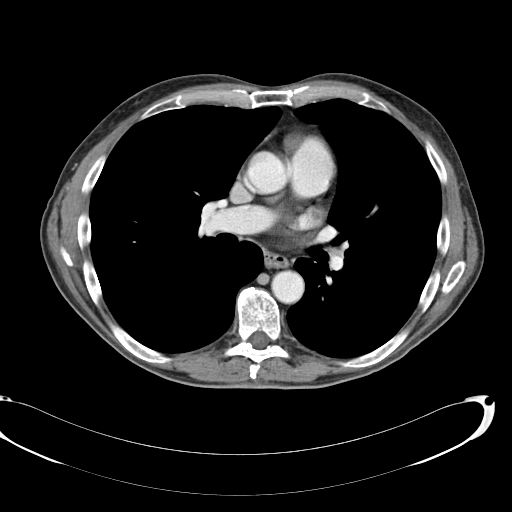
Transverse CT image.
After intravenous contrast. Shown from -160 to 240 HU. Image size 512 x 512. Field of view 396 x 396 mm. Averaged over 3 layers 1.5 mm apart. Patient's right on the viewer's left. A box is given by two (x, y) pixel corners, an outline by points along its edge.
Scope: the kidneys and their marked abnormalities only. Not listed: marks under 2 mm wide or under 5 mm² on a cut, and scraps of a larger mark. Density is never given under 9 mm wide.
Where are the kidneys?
No kidney is on this slice, which lies roughly 12 cm above the level of the kidney.
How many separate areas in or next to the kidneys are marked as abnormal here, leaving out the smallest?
None.